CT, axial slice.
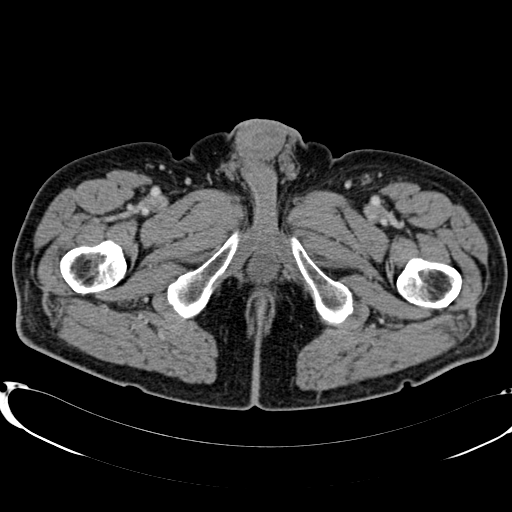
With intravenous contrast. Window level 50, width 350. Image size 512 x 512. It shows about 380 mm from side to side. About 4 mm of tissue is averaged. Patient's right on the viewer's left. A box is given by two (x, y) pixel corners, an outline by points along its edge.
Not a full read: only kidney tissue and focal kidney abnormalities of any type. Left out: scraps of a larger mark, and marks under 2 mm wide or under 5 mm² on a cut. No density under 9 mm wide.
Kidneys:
This slice is roughly 21 cm below the level of the kidney and shows no kidney.